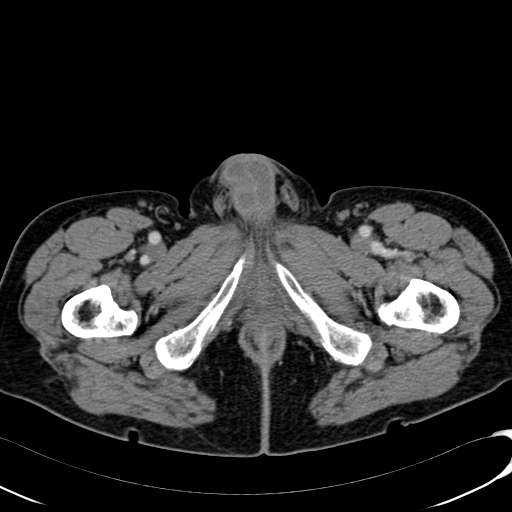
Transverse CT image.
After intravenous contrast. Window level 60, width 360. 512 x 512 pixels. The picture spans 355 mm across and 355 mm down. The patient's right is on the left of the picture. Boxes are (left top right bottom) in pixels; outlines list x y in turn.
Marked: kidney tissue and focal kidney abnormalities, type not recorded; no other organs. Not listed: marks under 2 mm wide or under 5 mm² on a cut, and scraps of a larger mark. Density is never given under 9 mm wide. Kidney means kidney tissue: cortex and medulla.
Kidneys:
No kidney is on this slice, which lies roughly 22 cm below the level of the kidneys.